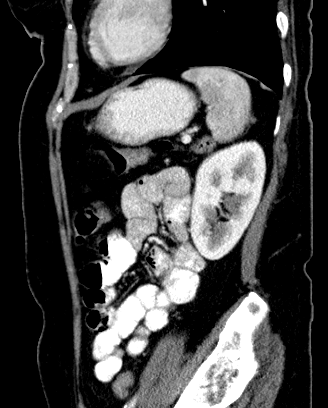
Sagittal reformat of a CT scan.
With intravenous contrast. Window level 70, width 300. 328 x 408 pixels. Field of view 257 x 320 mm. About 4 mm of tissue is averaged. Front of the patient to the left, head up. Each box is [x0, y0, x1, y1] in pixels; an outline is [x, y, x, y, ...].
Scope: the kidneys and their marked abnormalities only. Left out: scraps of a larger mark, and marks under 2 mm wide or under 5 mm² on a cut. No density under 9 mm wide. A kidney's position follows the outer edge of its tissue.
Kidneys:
Left kidney tissue: outline [241, 143, 255, 143, 261, 148, 264, 154, 266, 172, 261, 191, 260, 201, 254, 214, 251, 217, 250, 221, 247, 224, 236, 244, 227, 254, 217, 260, 210, 260, 199, 251, 191, 234, 191, 206, 195, 195, 195, 182, 197, 177, 197, 170, 204, 159].
No lesion is recorded in the left kidney on this cut.